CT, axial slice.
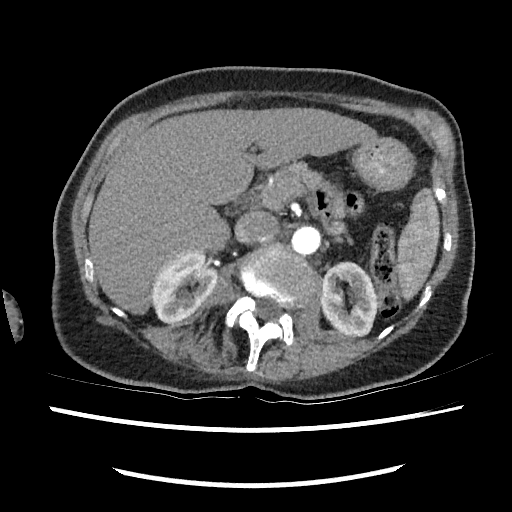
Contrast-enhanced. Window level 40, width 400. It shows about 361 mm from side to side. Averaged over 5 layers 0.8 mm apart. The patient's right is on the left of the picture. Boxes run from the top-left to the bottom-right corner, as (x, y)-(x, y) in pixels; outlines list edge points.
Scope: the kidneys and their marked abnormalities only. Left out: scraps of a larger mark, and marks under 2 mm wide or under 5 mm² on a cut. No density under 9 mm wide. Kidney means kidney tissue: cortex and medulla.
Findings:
The right renal parenchyma is at (151, 252)-(219, 324). The left renal parenchyma is at (320, 261)-(378, 337).
No abnormality is recorded in either kidney on this cut.